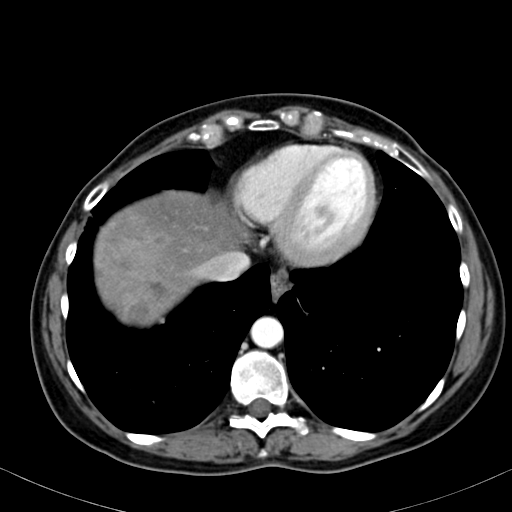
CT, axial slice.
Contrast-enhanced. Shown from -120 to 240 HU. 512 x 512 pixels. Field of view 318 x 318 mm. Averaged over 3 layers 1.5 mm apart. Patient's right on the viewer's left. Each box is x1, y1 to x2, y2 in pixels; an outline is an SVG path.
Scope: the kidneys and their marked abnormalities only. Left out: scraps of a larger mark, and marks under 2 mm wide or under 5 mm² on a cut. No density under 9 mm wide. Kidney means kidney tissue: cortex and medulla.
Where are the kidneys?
The slice lies above the level of the kidneys, by about 6 cm; no kidney tissue is cut.
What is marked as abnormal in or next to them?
None.